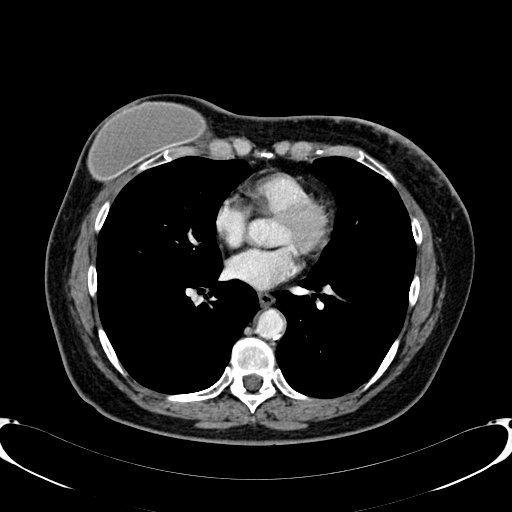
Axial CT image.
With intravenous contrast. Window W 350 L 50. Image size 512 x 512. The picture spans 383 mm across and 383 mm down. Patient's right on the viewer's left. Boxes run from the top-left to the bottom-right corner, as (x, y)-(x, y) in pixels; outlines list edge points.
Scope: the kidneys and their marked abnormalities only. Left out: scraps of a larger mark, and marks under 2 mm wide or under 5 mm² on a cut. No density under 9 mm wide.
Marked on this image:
No kidney is on this slice, which lies roughly 11 cm above the level of the kidneys.